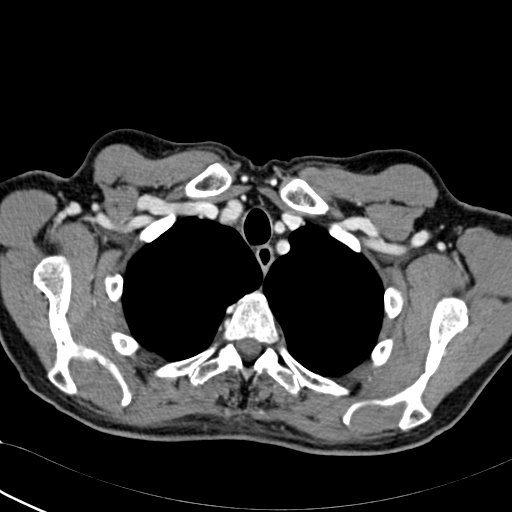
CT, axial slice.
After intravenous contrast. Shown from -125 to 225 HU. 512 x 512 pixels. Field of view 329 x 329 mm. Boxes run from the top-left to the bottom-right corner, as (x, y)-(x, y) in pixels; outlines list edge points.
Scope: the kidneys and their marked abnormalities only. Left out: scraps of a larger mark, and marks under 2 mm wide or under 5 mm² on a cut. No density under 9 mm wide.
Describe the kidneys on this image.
The slice lies above the level of the kidney, by about 24 cm; no kidney tissue is cut.